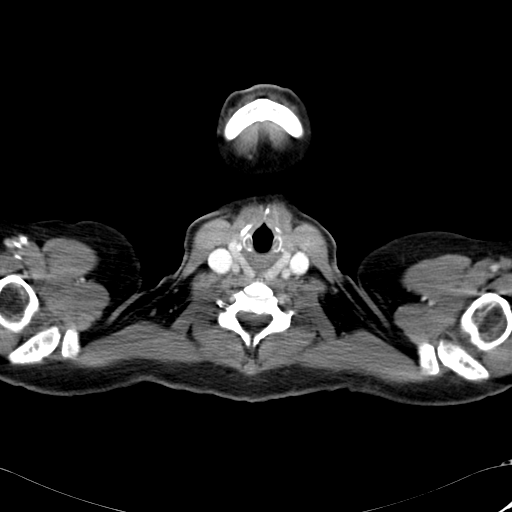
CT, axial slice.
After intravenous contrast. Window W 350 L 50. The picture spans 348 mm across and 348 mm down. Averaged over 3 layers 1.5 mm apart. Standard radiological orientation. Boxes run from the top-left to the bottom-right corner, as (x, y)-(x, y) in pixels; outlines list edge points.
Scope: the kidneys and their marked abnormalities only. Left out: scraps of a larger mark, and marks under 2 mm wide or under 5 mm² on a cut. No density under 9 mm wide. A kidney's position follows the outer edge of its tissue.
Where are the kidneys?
No kidney is on this slice, which lies roughly 29 cm above the level of the kidneys.
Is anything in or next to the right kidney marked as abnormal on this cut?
No.
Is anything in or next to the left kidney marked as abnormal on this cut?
No.